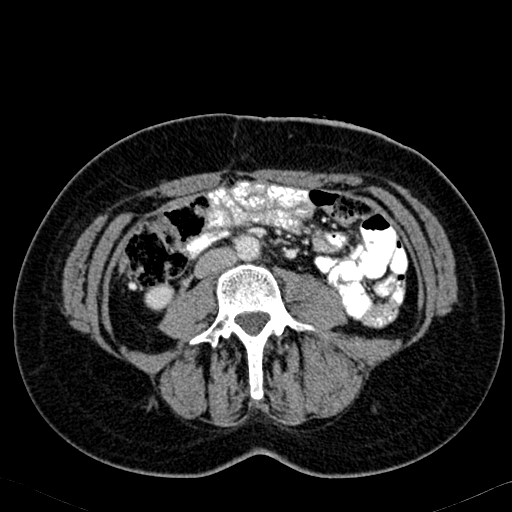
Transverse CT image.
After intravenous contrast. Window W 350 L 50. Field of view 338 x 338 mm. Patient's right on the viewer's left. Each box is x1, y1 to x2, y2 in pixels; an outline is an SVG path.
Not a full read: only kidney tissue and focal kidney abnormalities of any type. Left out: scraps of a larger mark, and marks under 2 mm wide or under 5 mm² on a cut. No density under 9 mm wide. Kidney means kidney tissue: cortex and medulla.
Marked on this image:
The right renal parenchyma is at x1=143 y1=283 x2=176 y2=311; the slice crosses its lower pole. The left kidney is not seen on this cut.
No lesion is recorded in the right kidney on this cut.